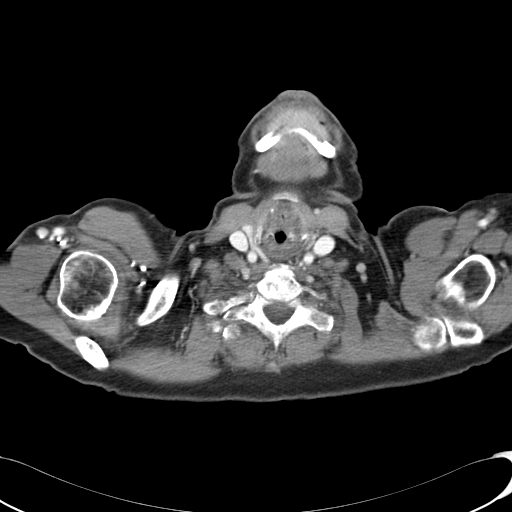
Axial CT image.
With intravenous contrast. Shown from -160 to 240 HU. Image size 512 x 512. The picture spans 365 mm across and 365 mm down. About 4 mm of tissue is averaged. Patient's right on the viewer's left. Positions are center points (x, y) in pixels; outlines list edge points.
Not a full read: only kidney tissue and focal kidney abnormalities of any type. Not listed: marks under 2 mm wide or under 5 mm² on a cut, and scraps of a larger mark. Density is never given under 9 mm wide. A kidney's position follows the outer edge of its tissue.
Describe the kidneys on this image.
This slice is roughly 25 cm above the level of the kidneys and shows no kidney.